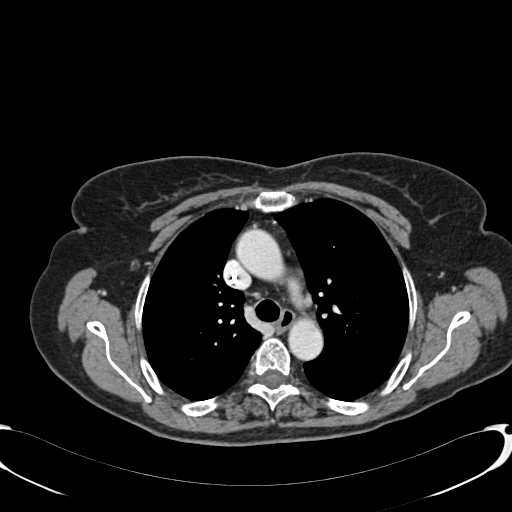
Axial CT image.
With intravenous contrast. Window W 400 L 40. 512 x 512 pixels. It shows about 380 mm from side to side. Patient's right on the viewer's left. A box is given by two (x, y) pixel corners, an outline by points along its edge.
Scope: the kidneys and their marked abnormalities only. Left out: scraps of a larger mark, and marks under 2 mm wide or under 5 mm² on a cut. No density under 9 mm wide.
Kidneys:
No kidney is on this slice, which lies about 18 cm above the level of the kidneys.